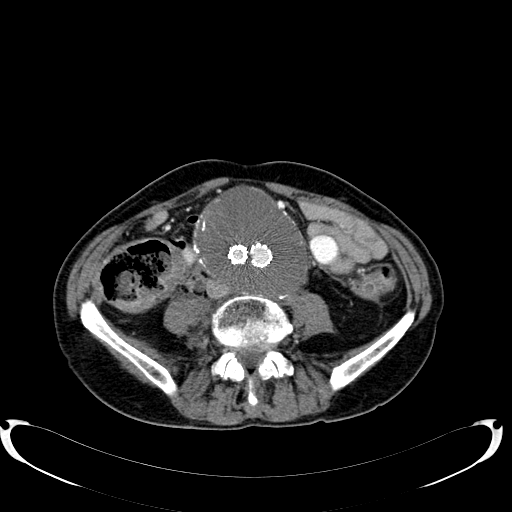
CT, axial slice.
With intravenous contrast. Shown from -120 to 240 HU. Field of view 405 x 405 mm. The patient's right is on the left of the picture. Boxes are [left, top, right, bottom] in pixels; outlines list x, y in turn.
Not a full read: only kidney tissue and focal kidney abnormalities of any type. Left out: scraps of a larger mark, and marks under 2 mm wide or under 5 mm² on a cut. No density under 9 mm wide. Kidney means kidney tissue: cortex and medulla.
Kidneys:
The slice lies below the level of the kidney, by less than 3 cm; no kidney tissue is cut.